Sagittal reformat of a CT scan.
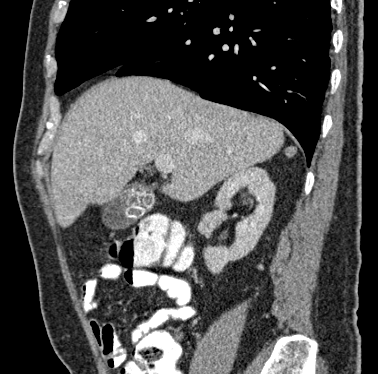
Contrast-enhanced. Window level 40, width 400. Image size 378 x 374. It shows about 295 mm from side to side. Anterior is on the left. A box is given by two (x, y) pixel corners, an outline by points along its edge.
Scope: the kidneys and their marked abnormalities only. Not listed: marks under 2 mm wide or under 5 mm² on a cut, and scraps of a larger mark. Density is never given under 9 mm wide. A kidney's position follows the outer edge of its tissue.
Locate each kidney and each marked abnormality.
Right kidney tissue: (204, 165)-(277, 274).
No abnormality is recorded in the right kidney on this cut.